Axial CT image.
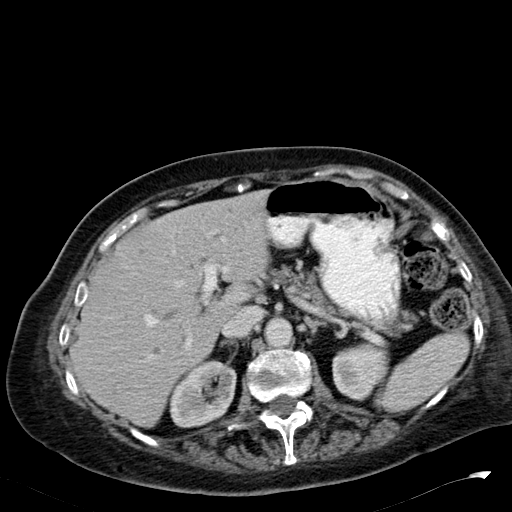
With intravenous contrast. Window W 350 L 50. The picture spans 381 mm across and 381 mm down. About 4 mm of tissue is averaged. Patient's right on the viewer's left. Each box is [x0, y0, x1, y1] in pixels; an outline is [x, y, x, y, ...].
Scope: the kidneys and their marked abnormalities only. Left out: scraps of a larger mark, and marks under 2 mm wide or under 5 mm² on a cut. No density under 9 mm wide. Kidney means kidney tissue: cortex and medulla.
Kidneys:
The right renal parenchyma is at [168, 359, 239, 430], at the level of its upper third. Left kidney [331, 344, 389, 403], at the level of its upper third.
No focal abnormality is marked in either kidney on this image.